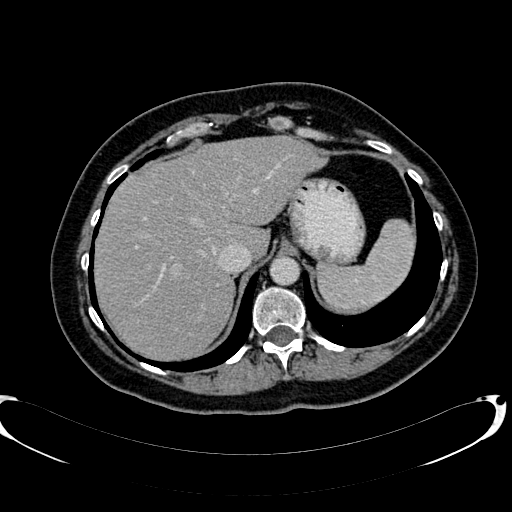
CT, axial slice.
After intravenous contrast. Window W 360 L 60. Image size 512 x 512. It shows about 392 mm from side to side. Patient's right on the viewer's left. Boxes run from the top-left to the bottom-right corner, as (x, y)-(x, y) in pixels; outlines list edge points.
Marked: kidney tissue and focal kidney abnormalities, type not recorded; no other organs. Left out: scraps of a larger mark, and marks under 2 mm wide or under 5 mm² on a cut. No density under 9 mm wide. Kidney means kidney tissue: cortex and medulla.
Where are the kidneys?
This slice is less than 3 cm above the level of the kidneys and shows no kidney.
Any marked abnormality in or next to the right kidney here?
No.
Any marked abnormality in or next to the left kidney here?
No.